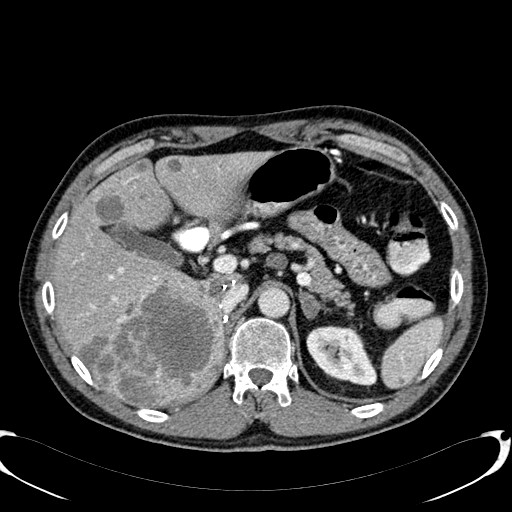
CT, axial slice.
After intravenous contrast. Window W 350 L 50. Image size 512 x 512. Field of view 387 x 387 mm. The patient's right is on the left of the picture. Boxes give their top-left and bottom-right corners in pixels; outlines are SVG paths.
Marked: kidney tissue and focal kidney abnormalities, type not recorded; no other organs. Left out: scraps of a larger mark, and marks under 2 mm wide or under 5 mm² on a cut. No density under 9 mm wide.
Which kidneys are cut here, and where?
No right kidney on this image. The left renal parenchyma is at x1=305 y1=325 x2=378 y2=387; the slice crosses its upper third.
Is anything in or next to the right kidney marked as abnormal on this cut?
No.
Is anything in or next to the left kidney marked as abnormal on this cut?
No. No focal abnormality is marked in the left kidney on this image.